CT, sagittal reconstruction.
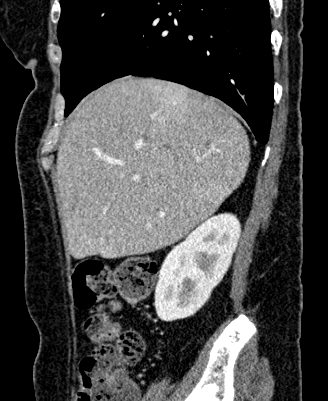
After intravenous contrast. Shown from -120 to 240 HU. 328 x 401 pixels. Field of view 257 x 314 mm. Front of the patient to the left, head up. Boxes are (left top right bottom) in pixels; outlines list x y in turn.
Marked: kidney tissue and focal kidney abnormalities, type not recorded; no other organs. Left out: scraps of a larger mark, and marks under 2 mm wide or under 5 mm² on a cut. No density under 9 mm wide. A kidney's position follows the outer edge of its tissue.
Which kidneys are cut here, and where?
Right kidney tissue: (153 213 243 323).
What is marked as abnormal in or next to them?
No lesion is recorded in the right kidney on this cut.